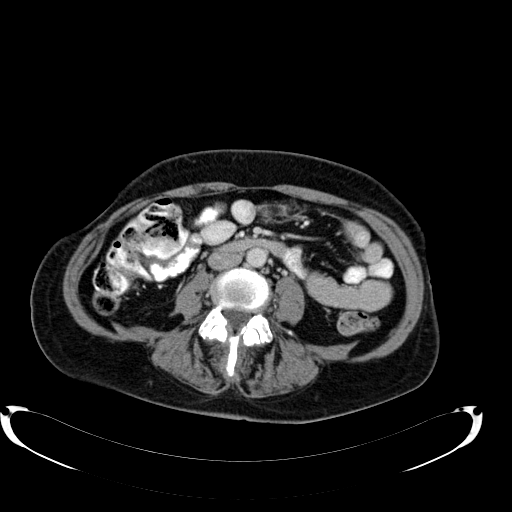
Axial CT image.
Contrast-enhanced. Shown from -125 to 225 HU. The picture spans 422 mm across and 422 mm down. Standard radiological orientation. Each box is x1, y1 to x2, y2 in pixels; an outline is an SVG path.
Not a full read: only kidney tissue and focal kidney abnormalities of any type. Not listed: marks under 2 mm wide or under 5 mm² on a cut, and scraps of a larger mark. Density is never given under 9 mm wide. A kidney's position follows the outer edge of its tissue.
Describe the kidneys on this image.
The slice lies below the level of the kidneys, by less than 3 cm; no kidney tissue is cut.